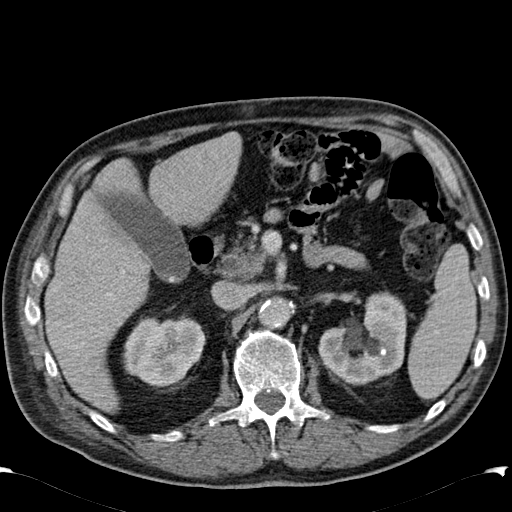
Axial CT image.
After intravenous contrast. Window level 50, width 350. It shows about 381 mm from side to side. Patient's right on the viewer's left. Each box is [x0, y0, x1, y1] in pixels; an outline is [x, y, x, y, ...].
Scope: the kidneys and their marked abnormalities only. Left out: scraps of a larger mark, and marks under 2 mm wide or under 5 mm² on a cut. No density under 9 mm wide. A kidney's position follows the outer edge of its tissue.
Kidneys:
Right kidney tissue: outline [182, 318, 188, 318, 197, 322, 204, 330, 205, 335, 205, 343, 202, 352, 199, 355, 199, 360, 191, 367, 187, 375, 178, 382, 170, 385, 152, 386, 140, 380, 132, 373, 126, 370, 124, 355, 128, 341, 140, 324, 149, 320, 157, 320, 161, 323, 164, 321, 176, 323], at the level of its upper third. Left kidney tissue: outline [377, 293, 388, 293, 395, 296, 403, 304, 405, 308, 406, 338, 404, 360, 402, 366, 399, 369, 386, 376, 379, 377, 376, 380, 365, 384, 350, 384, 347, 383, 343, 378, 338, 376, 323, 363, 319, 349, 320, 338, 325, 331, 332, 328, 337, 328, 340, 331, 340, 340, 342, 343, 342, 348, 346, 353, 354, 357, 374, 358, 378, 354, 379, 345, 365, 326, 365, 317, 366, 304, 369, 298].
No lesion is recorded in either kidney on this cut.